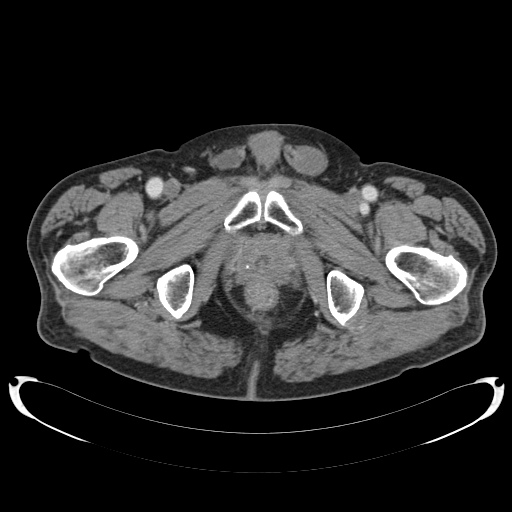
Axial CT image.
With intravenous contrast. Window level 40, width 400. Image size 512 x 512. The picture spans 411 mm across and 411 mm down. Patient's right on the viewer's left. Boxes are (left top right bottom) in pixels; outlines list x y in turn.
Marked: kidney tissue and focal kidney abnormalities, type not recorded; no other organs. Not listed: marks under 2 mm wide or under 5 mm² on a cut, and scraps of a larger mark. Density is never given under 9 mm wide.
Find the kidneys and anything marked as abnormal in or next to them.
No kidney is on this slice, which lies roughly 18 cm below the level of the kidneys.